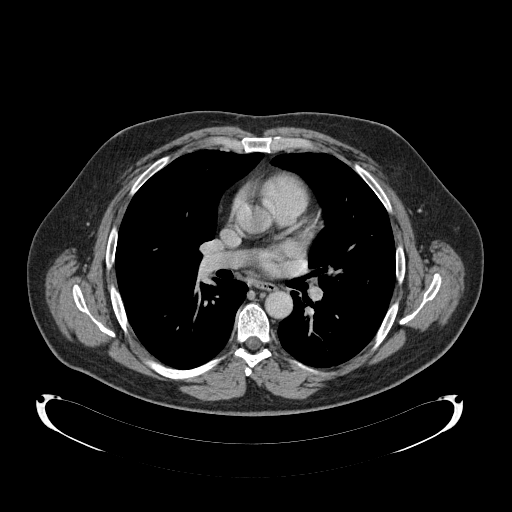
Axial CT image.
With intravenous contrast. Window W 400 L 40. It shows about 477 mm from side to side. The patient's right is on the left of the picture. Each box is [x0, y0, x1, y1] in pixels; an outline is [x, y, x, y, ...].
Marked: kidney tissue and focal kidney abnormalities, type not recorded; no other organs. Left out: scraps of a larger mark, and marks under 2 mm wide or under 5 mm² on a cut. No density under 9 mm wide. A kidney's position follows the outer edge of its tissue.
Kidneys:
No kidney is on this slice, which lies roughly 15 cm above the level of the kidneys.